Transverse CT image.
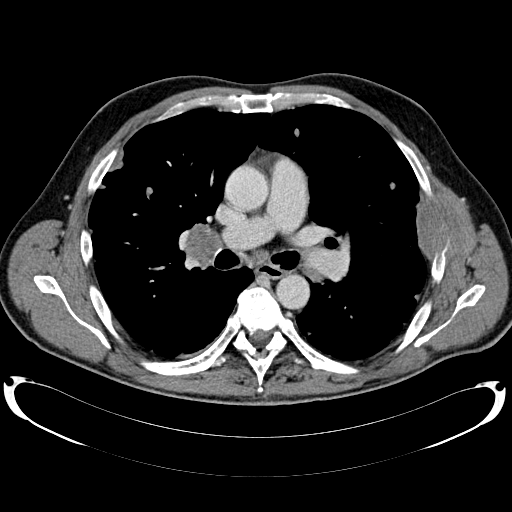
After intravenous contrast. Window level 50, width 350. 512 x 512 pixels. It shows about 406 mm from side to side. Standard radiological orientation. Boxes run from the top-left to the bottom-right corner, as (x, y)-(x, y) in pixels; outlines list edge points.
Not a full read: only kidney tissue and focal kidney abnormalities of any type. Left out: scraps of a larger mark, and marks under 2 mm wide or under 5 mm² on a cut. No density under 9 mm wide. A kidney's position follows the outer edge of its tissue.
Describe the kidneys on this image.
No kidney is on this slice, which lies roughly 16 cm above the level of the kidneys.